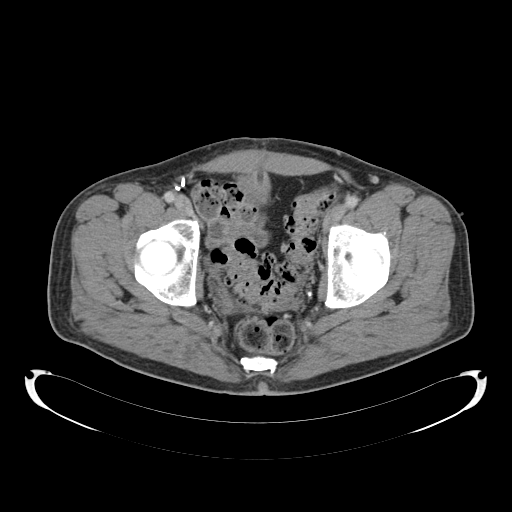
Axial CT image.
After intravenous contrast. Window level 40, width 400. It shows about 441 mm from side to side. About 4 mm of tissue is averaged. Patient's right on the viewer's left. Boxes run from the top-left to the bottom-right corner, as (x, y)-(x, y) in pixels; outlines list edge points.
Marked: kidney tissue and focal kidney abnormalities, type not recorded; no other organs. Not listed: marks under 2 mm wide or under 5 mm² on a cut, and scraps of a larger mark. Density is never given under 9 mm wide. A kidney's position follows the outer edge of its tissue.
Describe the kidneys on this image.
No kidney is on this slice, which lies about 13 cm below the level of the kidneys.